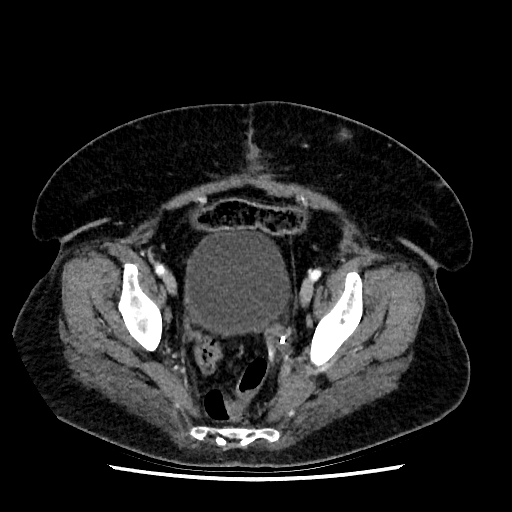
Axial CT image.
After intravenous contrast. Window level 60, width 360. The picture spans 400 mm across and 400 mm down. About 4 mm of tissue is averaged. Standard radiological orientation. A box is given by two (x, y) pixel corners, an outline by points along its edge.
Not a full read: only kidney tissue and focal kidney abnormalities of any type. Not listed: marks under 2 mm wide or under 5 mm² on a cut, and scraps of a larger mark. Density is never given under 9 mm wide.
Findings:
This slice is about 10 cm below the level of the kidneys and shows no kidney.